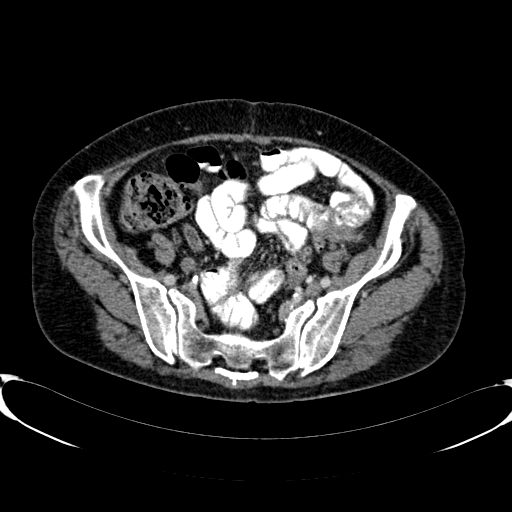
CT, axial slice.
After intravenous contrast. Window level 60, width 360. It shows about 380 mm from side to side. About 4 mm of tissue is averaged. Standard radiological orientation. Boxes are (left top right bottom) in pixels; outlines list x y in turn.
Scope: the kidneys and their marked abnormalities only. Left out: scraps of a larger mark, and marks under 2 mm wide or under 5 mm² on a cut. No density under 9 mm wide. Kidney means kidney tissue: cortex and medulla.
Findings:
The slice lies below the level of the kidney, by roughly 5 cm; no kidney tissue is cut.